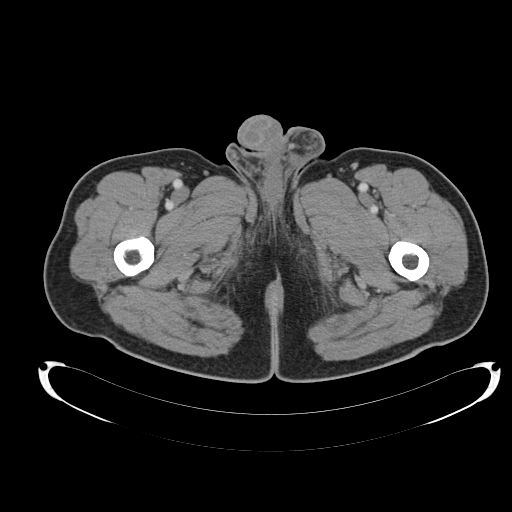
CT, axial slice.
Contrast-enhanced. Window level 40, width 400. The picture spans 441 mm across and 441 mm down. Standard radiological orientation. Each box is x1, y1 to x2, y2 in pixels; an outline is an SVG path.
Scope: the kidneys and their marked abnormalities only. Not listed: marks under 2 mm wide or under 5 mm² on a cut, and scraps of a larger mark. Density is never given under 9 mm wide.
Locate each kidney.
This slice is about 24 cm below the level of the kidneys and shows no kidney.
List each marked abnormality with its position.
None.